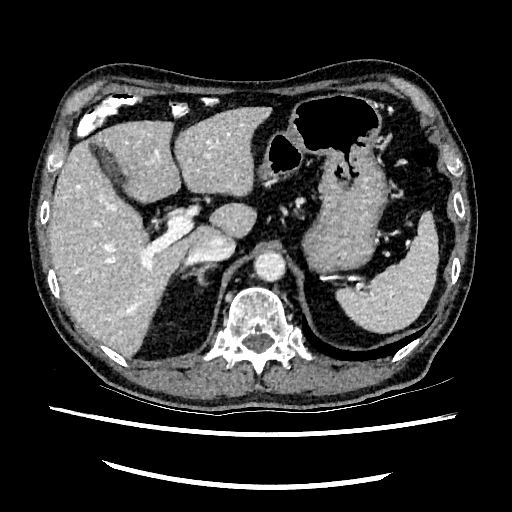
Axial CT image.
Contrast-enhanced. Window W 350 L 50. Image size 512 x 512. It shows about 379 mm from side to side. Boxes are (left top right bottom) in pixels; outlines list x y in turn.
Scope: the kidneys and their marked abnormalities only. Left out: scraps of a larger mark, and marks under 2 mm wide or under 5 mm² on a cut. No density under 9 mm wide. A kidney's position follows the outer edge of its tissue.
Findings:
This slice is less than 3 cm above the level of the kidneys and shows no kidney.